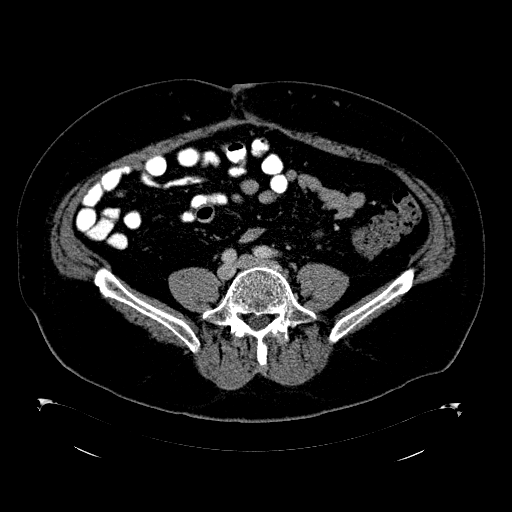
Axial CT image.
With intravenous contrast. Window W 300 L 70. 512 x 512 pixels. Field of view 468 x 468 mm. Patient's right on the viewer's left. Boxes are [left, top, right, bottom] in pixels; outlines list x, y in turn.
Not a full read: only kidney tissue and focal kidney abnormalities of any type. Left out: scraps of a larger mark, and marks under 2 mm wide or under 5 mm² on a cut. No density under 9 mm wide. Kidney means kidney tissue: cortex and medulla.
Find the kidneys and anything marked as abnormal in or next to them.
The slice lies below the level of the kidneys, by about 6 cm; no kidney tissue is cut.